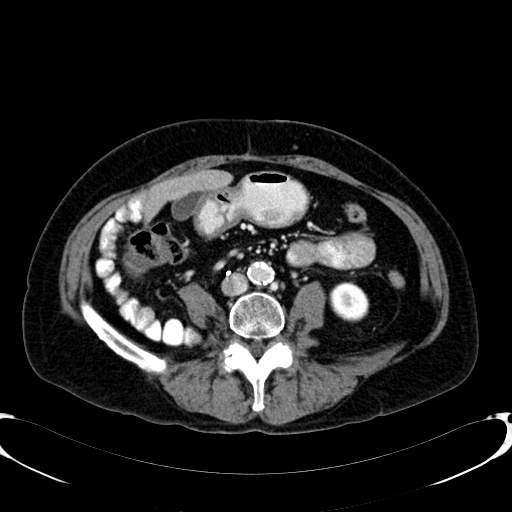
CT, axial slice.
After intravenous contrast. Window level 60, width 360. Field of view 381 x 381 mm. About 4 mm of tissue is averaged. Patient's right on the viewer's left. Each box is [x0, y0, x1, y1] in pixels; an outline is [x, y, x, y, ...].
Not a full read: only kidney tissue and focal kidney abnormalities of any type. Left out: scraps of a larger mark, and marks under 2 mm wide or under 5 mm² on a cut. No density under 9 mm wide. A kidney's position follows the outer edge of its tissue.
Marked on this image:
No right kidney on this image. Left kidney tissue: [330, 282, 370, 322]; the slice crosses its lower pole.
No focal abnormality is marked in the left kidney on this image.